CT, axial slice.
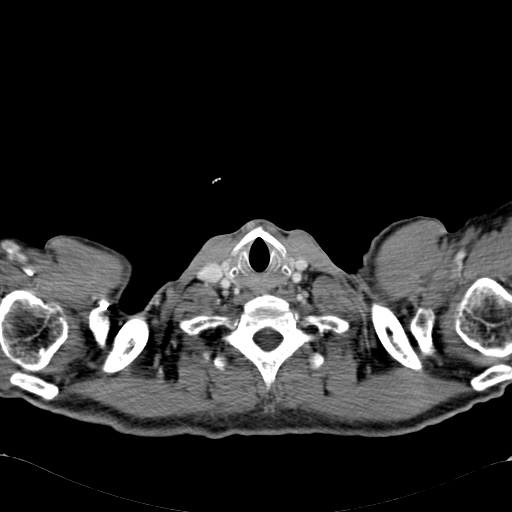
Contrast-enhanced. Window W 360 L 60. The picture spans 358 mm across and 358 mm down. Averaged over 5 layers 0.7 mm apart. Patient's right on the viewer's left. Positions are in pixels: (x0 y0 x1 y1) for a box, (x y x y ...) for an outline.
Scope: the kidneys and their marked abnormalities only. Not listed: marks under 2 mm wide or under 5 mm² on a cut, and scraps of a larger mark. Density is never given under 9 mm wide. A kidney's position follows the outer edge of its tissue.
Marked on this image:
This slice is roughly 28 cm above the level of the kidney and shows no kidney.